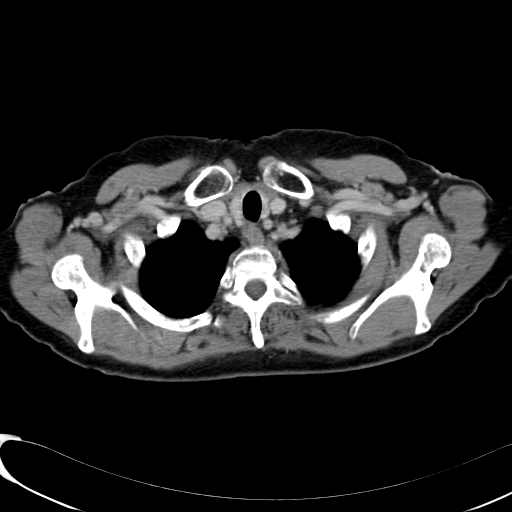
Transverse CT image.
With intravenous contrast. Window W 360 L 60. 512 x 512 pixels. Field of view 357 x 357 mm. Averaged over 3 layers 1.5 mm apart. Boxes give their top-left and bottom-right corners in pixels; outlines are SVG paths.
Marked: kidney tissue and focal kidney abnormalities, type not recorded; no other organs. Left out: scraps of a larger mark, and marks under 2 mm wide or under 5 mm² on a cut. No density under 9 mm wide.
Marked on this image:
The slice lies above the level of the kidneys, by about 24 cm; no kidney tissue is cut.